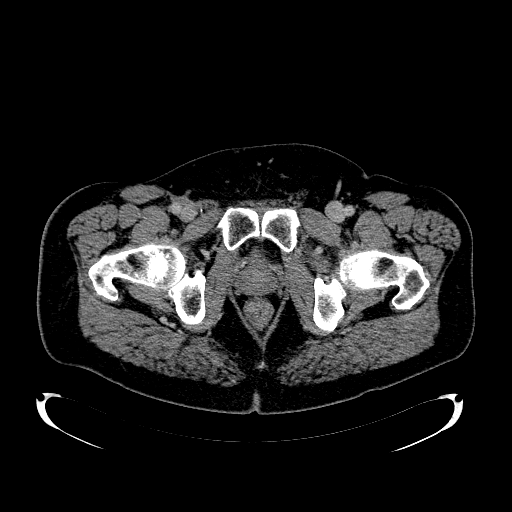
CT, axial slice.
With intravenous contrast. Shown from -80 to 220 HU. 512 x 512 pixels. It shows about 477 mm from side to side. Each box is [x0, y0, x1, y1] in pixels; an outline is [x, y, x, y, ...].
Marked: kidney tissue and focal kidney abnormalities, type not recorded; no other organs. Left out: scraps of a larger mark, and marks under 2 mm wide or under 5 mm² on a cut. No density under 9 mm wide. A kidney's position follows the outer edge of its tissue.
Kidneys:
The slice lies below the level of the kidneys, by roughly 22 cm; no kidney tissue is cut.